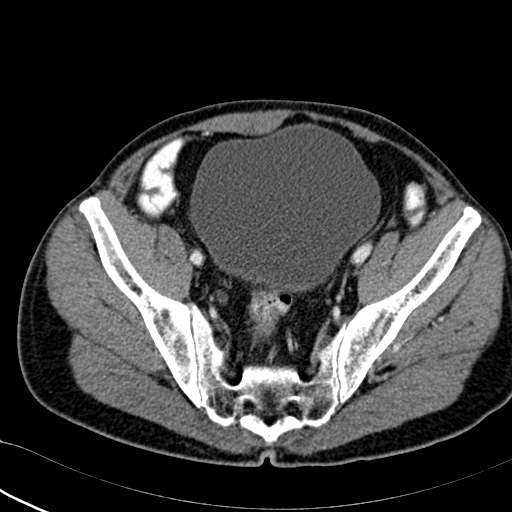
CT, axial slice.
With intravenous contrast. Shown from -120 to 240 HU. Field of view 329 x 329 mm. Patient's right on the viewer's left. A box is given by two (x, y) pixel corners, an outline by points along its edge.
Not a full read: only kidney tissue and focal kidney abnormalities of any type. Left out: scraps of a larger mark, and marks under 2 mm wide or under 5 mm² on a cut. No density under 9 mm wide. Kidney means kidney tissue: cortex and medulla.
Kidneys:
No kidney is on this slice, which lies roughly 11 cm below the level of the kidney.